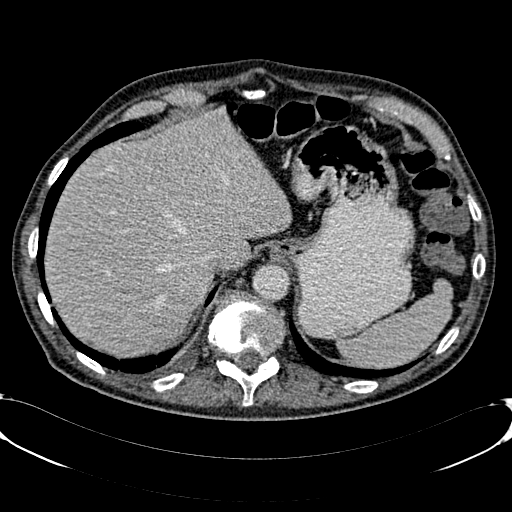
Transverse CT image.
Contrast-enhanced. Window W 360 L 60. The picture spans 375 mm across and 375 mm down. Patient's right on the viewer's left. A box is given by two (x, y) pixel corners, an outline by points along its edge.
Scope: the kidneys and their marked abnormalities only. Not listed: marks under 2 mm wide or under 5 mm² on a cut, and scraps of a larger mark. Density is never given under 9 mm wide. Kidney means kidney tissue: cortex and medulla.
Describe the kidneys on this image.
The slice lies above the level of the kidneys, by roughly 3 cm; no kidney tissue is cut.